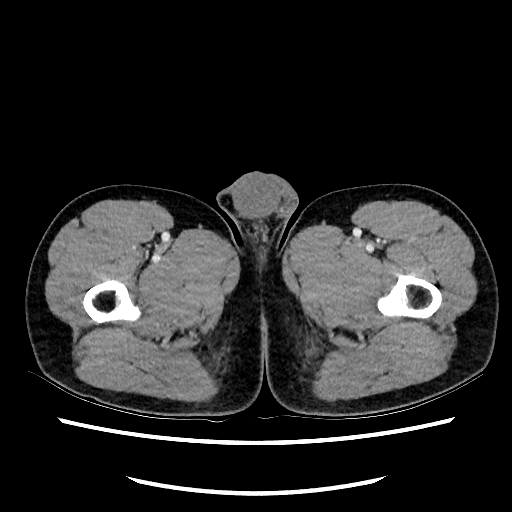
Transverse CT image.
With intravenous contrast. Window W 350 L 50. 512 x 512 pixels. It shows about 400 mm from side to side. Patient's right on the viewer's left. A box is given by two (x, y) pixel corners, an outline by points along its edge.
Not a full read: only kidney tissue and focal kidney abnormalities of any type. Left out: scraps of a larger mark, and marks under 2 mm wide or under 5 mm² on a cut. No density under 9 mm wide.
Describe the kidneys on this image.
No kidney is on this slice, which lies about 26 cm below the level of the kidneys.